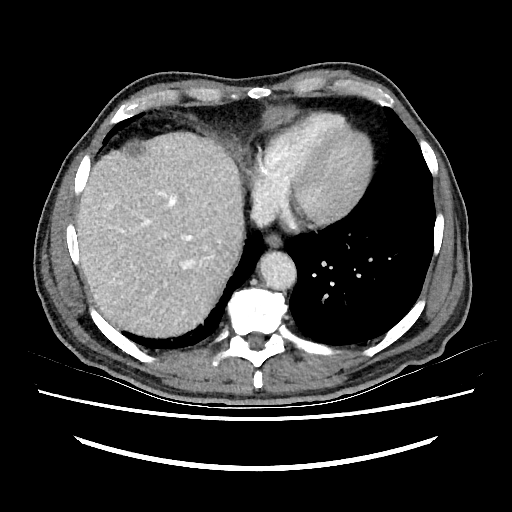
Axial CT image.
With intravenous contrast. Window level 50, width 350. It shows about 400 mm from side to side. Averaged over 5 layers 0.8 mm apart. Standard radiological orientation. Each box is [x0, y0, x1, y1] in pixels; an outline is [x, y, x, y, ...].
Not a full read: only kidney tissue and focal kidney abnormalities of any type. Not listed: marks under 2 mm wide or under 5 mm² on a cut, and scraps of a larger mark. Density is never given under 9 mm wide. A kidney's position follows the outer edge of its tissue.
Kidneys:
This slice is about 6 cm above the level of the kidneys and shows no kidney.